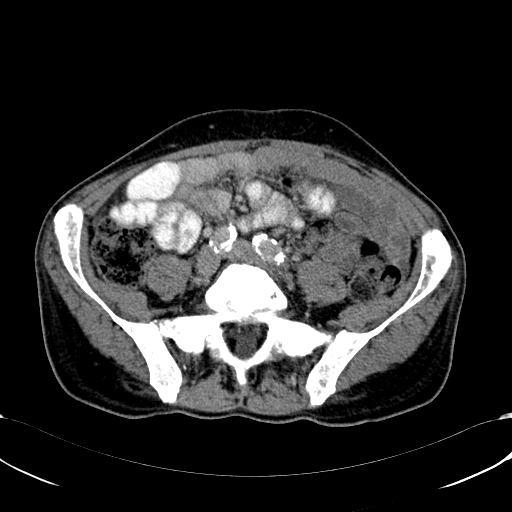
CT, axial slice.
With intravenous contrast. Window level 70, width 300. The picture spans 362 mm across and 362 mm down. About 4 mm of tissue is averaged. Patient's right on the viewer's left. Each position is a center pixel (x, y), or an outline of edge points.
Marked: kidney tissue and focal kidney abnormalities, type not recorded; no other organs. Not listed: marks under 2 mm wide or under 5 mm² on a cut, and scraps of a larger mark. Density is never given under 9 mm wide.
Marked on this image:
No kidney is on this slice, which lies roughly 4 cm below the level of the kidneys.